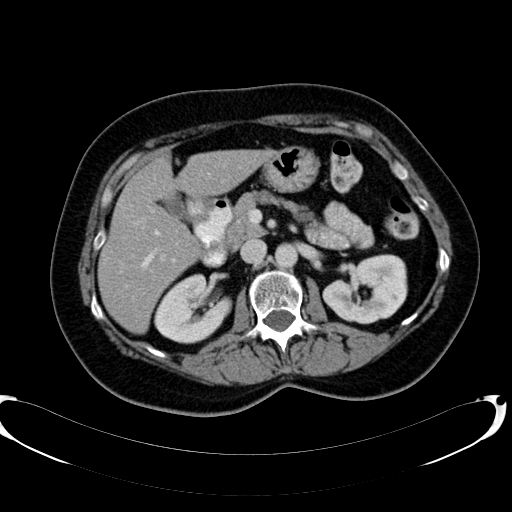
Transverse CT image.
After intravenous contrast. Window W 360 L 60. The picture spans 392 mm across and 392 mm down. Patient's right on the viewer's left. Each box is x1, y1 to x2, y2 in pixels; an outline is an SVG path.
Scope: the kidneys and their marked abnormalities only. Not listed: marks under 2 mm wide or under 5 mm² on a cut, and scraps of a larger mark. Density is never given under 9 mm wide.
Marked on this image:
Right kidney x1=153 y1=272 x2=233 y2=344; the slice crosses its mid portion. The left renal parenchyma is at x1=320 y1=253 x2=410 y2=326.
No lesion is recorded in either kidney on this cut.